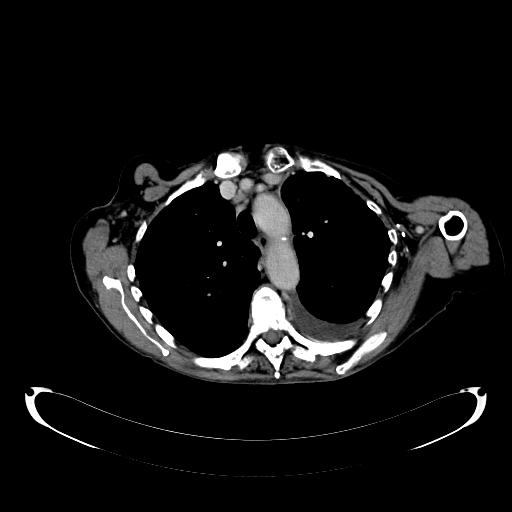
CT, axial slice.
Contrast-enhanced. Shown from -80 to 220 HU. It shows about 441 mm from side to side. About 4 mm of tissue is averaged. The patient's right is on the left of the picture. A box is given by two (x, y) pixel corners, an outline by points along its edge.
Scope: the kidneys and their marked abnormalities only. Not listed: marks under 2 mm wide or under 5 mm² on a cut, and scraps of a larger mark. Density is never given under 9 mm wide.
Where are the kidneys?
The slice lies above the level of the kidneys, by about 16 cm; no kidney tissue is cut.
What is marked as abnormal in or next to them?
None.